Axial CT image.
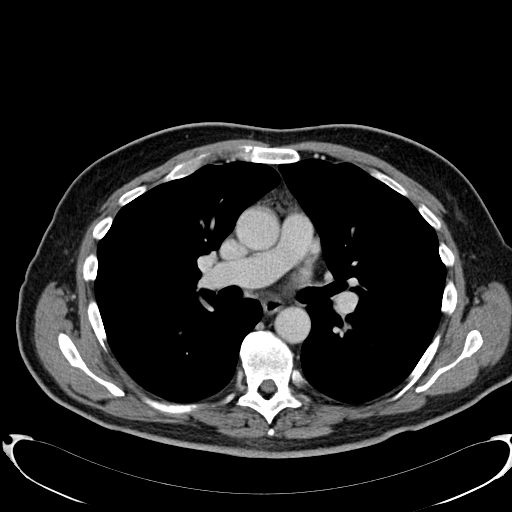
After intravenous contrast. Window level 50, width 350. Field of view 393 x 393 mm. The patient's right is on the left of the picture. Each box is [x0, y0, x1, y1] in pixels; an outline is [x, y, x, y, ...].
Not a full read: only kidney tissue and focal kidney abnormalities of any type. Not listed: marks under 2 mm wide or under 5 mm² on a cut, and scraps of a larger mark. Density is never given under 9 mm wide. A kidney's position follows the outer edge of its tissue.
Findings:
No kidney is on this slice, which lies about 17 cm above the level of the kidneys.